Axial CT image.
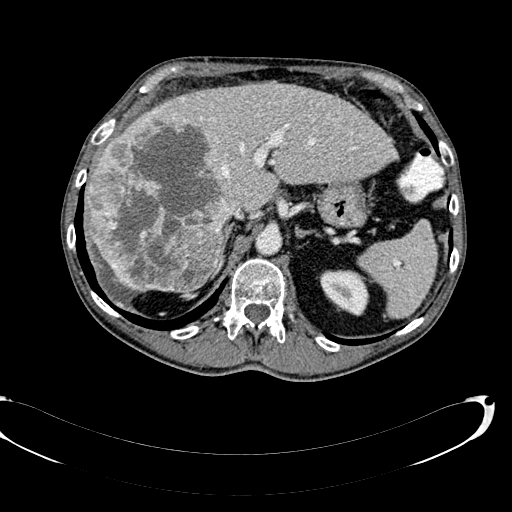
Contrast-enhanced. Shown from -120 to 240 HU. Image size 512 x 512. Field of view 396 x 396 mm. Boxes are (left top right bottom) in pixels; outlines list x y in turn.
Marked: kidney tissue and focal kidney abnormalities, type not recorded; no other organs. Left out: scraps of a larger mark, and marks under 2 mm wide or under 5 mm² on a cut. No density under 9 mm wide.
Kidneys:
No right kidney on this image. Left kidney (319 268 370 317); the slice crosses its upper third.
No focal abnormality is marked in the left kidney on this image.